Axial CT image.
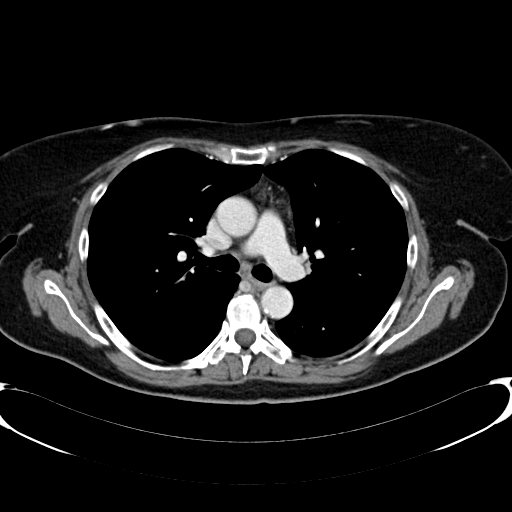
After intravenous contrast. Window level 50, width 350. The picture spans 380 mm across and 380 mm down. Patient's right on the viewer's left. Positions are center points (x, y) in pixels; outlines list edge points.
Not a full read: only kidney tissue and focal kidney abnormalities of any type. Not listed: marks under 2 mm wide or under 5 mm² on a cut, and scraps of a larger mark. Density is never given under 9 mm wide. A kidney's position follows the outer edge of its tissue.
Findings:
This slice is about 17 cm above the level of the kidney and shows no kidney.